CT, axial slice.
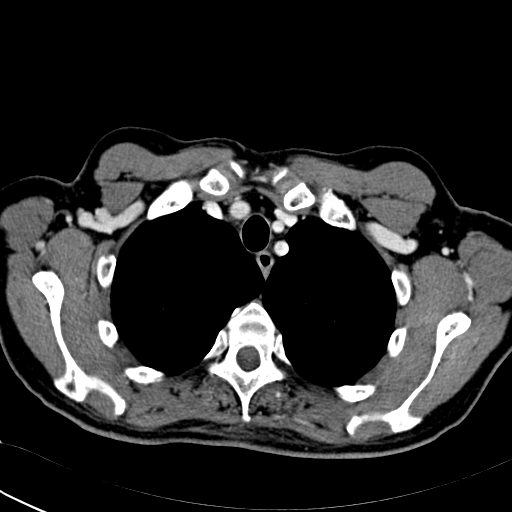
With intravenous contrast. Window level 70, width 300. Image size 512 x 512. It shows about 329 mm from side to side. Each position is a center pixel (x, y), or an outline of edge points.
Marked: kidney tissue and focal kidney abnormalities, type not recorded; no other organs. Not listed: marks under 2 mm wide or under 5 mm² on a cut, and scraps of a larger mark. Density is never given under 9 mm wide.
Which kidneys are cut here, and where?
The slice lies above the level of the kidney, by about 23 cm; no kidney tissue is cut.
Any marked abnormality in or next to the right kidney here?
No.
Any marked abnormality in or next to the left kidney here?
No.